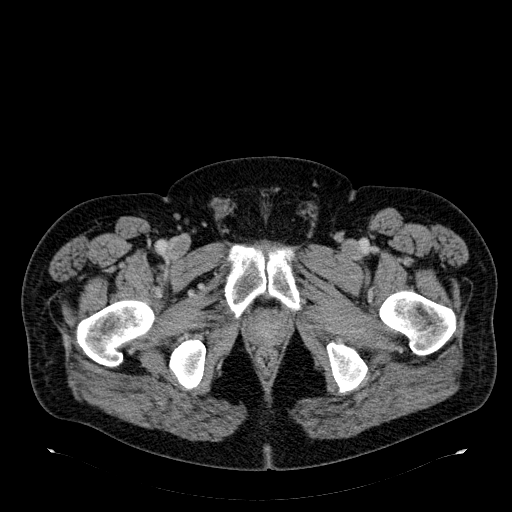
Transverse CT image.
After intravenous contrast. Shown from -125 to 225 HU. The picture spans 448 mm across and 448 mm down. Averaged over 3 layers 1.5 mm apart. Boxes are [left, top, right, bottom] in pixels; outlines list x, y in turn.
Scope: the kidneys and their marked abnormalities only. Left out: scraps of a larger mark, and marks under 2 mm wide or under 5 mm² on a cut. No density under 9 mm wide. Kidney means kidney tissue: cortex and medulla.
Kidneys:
No kidney is on this slice, which lies about 25 cm below the level of the kidneys.